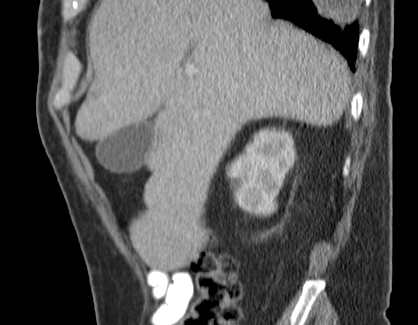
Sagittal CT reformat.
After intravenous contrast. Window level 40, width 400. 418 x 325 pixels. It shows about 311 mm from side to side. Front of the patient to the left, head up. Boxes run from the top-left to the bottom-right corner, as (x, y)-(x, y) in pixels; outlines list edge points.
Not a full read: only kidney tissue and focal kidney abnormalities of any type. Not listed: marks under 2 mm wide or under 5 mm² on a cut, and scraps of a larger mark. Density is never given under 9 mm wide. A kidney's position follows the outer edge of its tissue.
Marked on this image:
The right renal parenchyma is at (225, 127)-(298, 219).
Focal lesion of the right kidney, at (230, 179)-(241, 192); only its edge is cut here.